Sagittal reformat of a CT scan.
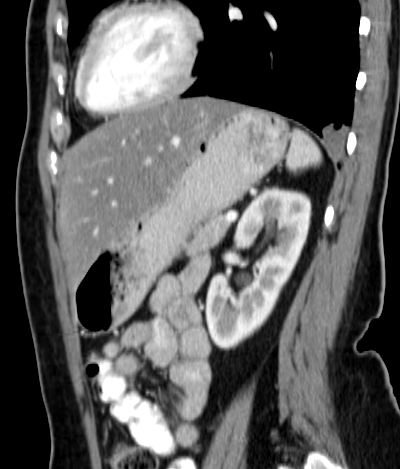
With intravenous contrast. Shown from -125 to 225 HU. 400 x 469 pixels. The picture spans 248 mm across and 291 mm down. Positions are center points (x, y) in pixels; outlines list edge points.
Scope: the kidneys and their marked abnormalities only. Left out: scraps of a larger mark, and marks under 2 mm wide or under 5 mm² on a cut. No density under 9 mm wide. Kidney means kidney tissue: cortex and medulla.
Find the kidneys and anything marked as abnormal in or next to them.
Left kidney tissue: outline (272, 190) (299, 191) (302, 192) (310, 201) (311, 216) (304, 245) (287, 282) (280, 289) (280, 294) (277, 301) (261, 326) (235, 347) (228, 349) (219, 348) (213, 342) (209, 334) (205, 318) (205, 306) (208, 287) (213, 276) (227, 276) (230, 289) (233, 294) (236, 297) (237, 297) (240, 294) (241, 290) (250, 285) (257, 277) (263, 260) (274, 246) (279, 237) (280, 231) (278, 229) (277, 223) (274, 222) (271, 225) (268, 225) (265, 222) (262, 229) (258, 232) (254, 241) (251, 244) (242, 245) (236, 241) (235, 237) (237, 225) (249, 203) (264, 192).